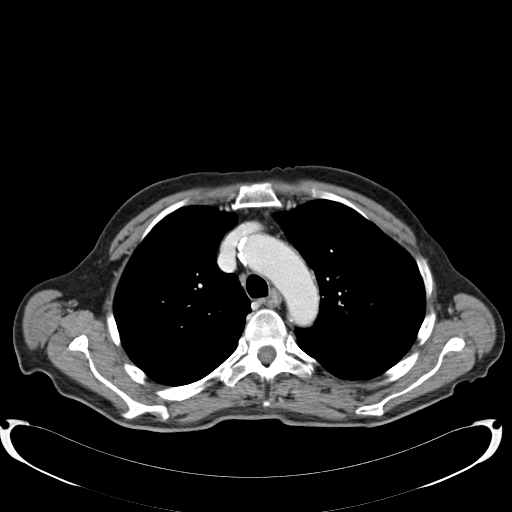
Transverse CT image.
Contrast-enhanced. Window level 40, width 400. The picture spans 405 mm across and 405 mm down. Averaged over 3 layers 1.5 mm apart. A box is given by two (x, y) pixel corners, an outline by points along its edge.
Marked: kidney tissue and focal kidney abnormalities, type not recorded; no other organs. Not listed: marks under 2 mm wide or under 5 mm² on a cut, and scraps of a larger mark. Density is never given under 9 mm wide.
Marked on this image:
This slice is roughly 22 cm above the level of the kidney and shows no kidney.